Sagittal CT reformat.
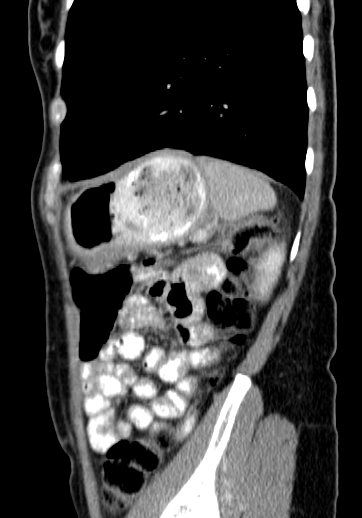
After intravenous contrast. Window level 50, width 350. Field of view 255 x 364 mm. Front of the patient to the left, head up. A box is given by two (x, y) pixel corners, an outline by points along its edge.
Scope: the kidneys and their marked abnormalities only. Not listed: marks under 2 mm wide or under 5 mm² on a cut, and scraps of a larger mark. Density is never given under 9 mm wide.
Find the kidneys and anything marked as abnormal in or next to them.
Left kidney (253, 243)-(287, 301).
The left kidney shows no marked abnormality here.